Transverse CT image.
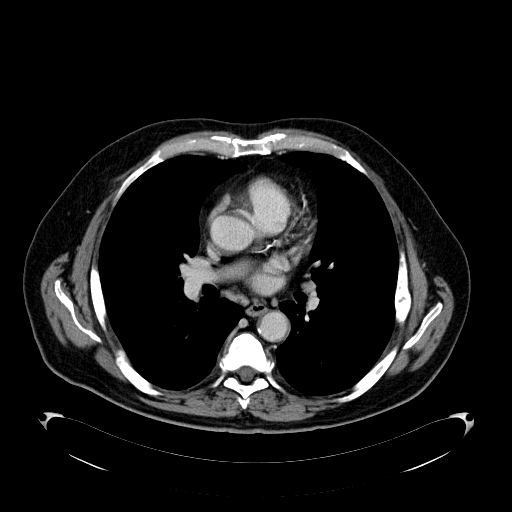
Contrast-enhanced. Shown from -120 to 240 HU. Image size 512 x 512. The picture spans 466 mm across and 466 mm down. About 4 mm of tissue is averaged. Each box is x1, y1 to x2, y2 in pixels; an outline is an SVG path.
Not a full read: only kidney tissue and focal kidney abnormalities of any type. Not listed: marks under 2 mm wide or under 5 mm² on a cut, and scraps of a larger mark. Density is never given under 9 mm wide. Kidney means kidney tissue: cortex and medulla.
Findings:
The slice lies above the level of the kidneys, by about 17 cm; no kidney tissue is cut.